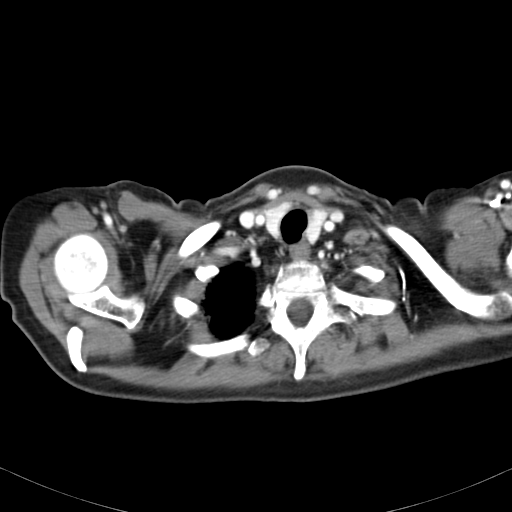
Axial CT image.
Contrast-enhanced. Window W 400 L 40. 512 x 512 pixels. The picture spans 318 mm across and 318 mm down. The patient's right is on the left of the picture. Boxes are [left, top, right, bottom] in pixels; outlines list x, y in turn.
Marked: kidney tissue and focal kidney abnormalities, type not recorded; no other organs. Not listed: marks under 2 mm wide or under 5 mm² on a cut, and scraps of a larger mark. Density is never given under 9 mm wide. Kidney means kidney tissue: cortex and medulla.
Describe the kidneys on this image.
The slice lies above the level of the kidneys, by about 24 cm; no kidney tissue is cut.